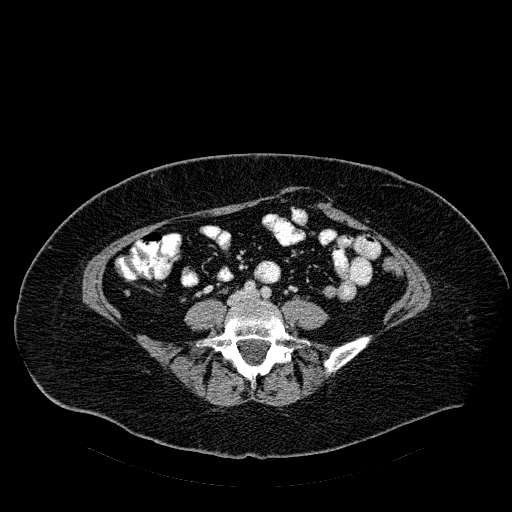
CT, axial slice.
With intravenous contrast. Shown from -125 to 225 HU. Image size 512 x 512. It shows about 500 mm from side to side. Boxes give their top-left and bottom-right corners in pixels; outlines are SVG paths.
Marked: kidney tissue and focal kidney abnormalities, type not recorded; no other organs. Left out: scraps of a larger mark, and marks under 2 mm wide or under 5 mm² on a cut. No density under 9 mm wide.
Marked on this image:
No kidney is on this slice, which lies about 5 cm below the level of the kidneys.